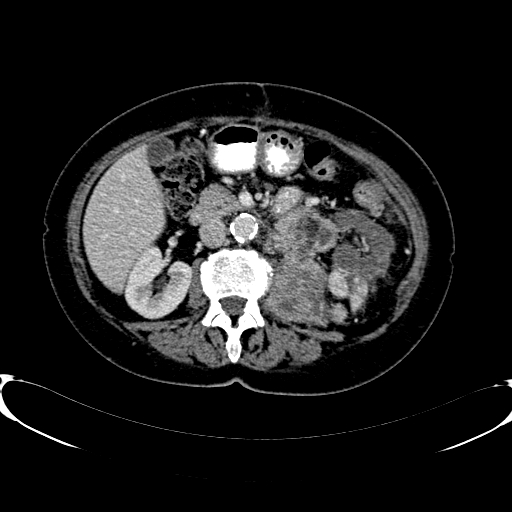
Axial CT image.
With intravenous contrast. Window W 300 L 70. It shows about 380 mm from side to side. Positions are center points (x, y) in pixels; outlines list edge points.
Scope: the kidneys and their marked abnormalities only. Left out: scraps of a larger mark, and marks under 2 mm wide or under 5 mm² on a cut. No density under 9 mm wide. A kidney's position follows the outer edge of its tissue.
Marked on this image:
Right kidney tissue: outline (154, 247) (158, 247) (160, 252) (162, 253) (163, 267) (160, 270) (159, 274) (155, 277) (154, 282) (152, 283) (153, 296) (161, 294) (168, 282) (170, 281) (171, 277) (168, 272) (170, 271) (172, 265) (176, 262) (175, 261) (182, 261) (189, 265) (191, 270) (193, 271) (193, 278) (191, 279) (190, 287) (186, 293) (185, 298) (171, 313) (169, 313) (166, 317) (150, 319) (143, 317) (142, 315) (131, 309) (131, 307) (128, 305) (127, 299) (125, 298) (125, 287) (127, 286) (128, 276) (131, 273) (133, 265) (144, 252). The left renal fossa holds no kidney.